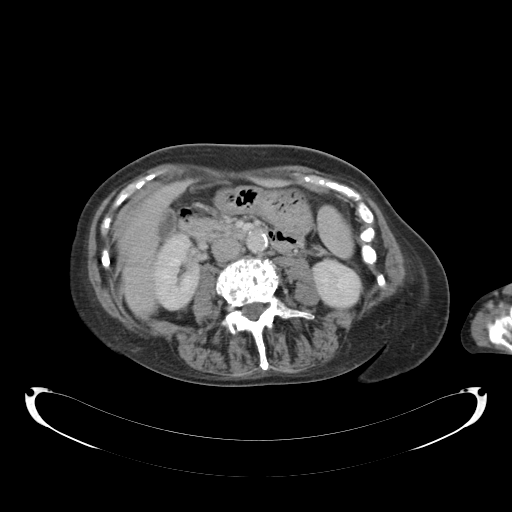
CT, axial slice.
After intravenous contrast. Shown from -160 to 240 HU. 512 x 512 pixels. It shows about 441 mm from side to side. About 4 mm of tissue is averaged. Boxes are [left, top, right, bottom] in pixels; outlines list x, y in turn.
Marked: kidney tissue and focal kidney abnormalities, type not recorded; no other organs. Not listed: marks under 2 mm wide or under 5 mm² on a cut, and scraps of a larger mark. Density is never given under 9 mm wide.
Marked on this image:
The right renal parenchyma is at [151, 231, 202, 313]. The left renal parenchyma is at [311, 258, 364, 310], cut through its lower third.
No focal abnormality is marked in either kidney on this image.